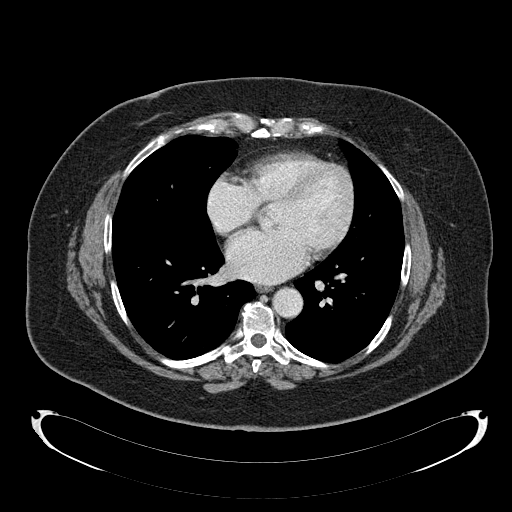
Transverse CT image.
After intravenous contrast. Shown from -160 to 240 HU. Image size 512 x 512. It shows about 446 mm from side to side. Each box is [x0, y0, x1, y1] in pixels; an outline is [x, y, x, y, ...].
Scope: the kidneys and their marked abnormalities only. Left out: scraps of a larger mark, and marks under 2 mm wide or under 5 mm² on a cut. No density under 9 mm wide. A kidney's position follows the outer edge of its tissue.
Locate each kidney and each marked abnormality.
No kidney is on this slice, which lies about 12 cm above the level of the kidneys.